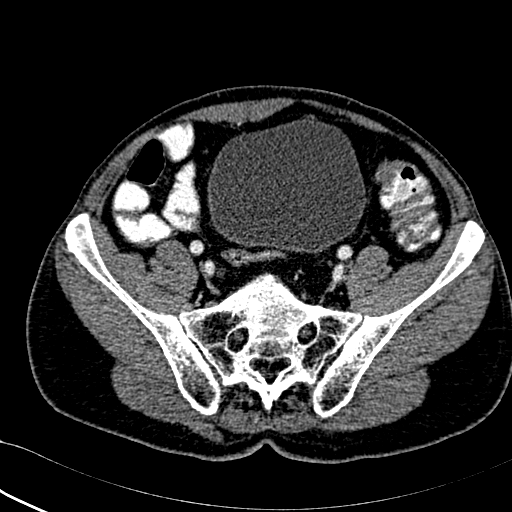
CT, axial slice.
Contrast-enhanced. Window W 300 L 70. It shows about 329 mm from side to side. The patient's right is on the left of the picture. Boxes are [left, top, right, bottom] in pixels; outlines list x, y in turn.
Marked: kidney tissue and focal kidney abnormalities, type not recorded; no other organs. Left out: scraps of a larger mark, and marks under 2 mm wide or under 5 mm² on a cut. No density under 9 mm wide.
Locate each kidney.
No kidney is on this slice, which lies roughly 9 cm below the level of the kidney.
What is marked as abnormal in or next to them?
None.